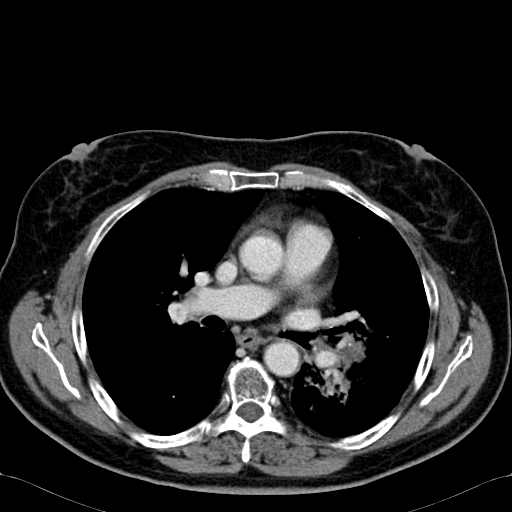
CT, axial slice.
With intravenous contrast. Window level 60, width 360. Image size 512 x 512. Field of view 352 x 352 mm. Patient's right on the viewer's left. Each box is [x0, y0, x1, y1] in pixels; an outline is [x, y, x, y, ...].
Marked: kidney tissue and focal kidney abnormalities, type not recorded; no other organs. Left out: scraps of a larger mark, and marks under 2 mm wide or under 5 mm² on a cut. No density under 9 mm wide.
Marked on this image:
The slice lies above the level of the kidney, by roughly 15 cm; no kidney tissue is cut.